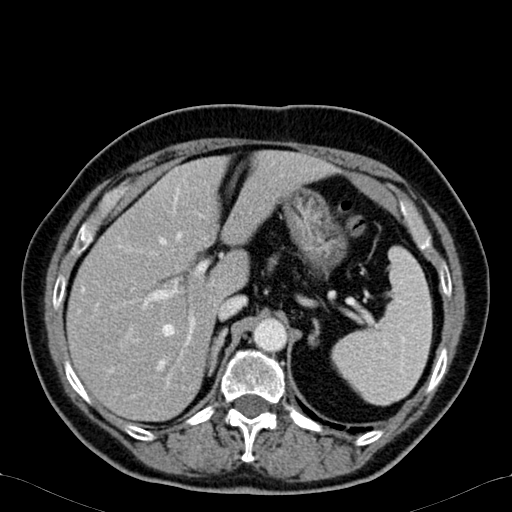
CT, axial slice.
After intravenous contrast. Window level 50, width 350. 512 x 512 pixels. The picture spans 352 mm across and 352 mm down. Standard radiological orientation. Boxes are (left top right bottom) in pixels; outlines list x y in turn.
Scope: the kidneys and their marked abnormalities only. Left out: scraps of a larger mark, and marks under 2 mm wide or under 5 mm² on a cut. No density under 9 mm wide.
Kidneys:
The slice lies above the level of the kidney, by less than 3 cm; no kidney tissue is cut.